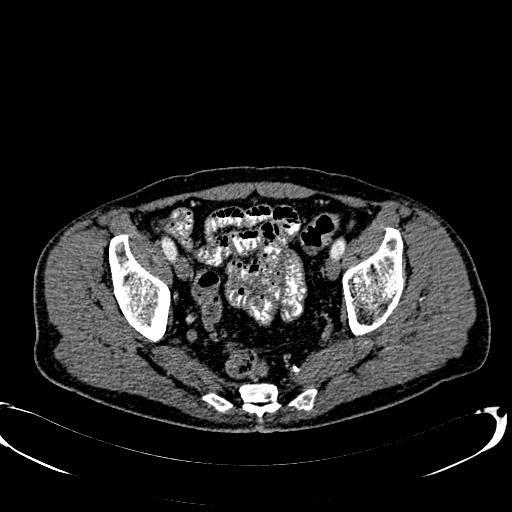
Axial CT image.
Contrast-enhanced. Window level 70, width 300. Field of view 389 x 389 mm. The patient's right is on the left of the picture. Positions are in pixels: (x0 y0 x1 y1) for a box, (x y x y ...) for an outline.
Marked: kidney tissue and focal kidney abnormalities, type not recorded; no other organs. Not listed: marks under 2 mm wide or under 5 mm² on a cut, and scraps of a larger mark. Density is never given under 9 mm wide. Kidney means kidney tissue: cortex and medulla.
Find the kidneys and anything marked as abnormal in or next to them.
This slice is roughly 13 cm below the level of the kidney and shows no kidney.